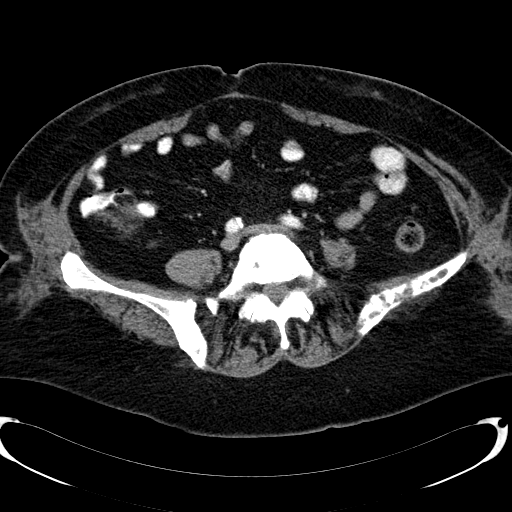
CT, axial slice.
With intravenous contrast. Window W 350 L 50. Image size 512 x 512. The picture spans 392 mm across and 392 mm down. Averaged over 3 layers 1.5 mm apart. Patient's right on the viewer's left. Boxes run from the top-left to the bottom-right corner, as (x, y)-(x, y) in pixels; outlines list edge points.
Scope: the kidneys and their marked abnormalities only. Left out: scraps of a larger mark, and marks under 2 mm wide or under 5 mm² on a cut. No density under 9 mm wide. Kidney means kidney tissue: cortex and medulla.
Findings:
This slice is about 6 cm below the level of the kidneys and shows no kidney.